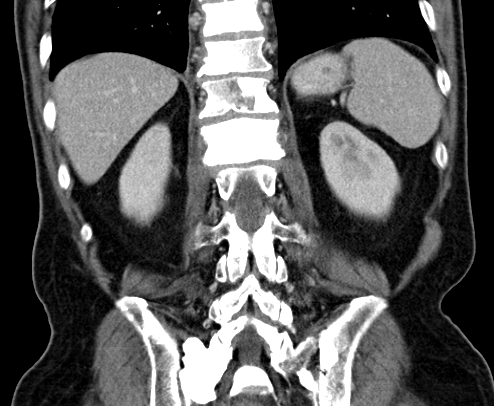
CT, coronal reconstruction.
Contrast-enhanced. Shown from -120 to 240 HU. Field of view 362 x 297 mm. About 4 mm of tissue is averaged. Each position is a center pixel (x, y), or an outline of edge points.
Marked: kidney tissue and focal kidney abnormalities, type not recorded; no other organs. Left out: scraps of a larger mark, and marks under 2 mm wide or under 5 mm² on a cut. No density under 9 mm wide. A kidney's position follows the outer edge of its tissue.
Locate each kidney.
Right kidney tissue: outline (155, 125) (164, 125) (169, 129) (170, 146) (172, 150) (172, 165) (170, 167) (170, 172) (167, 180) (165, 182) (162, 204) (159, 208) (158, 213) (151, 219) (142, 219) (139, 221) (132, 217) (128, 217) (121, 209) (121, 200) (119, 196) (120, 177) (124, 165) (131, 155) (132, 151) (138, 144) (141, 137) (148, 129). Left kidney tissue: outline (335, 121) (343, 121) (351, 124) (391, 158) (398, 174) (399, 188) (398, 194) (394, 199) (393, 204) (388, 208) (388, 213) (386, 215) (374, 217) (372, 215) (366, 215) (345, 205) (340, 201) (329, 184) (321, 163) (320, 138) (324, 127).
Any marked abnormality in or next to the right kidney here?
None to list on this cut.
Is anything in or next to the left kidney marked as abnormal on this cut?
No. No lesion is recorded in the left kidney on this cut.